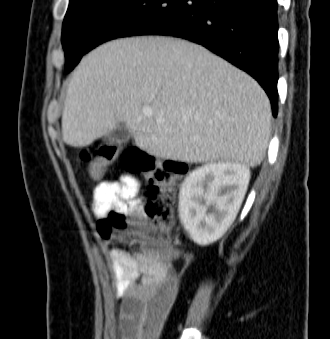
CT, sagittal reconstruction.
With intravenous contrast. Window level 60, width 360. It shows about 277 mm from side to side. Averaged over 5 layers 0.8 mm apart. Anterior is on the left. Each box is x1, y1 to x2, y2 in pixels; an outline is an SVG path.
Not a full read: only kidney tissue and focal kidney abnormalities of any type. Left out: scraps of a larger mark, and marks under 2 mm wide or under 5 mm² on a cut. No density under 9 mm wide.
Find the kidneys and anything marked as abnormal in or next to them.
Right kidney tissue: outline M214 162H236L246 166L251 171L250 181L248 189L243 197L236 219L225 235L214 243H211L206 246H199L188 236L181 223L179 215L180 191L188 175L199 167Z.
No focal abnormality is marked in the right kidney on this image.